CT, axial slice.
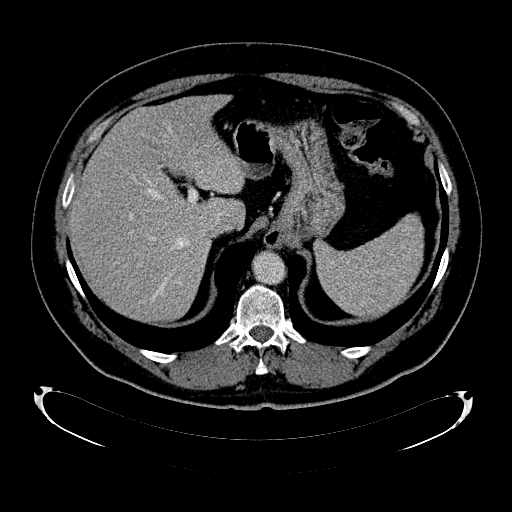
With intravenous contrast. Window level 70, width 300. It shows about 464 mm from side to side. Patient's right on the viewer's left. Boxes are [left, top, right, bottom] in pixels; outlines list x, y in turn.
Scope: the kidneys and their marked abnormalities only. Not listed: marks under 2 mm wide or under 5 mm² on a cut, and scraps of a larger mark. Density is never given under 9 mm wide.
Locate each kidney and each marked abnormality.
This slice is about 3 cm above the level of the kidneys and shows no kidney.